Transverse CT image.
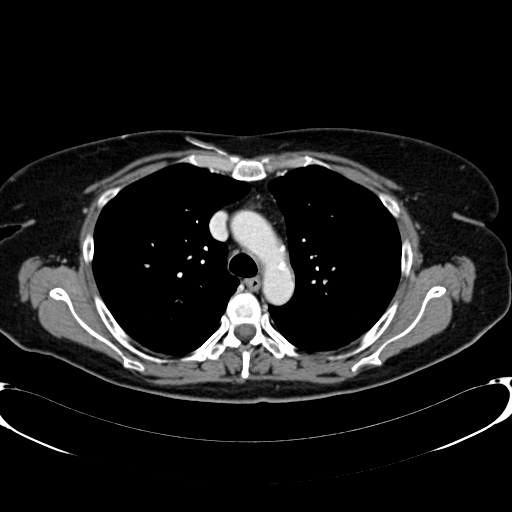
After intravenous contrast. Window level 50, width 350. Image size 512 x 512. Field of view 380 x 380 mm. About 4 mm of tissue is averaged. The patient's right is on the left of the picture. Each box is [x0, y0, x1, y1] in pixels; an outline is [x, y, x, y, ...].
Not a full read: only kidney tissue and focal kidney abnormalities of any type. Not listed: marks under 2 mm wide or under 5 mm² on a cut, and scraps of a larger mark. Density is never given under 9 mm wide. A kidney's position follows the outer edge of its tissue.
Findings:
The slice lies above the level of the kidney, by about 19 cm; no kidney tissue is cut.